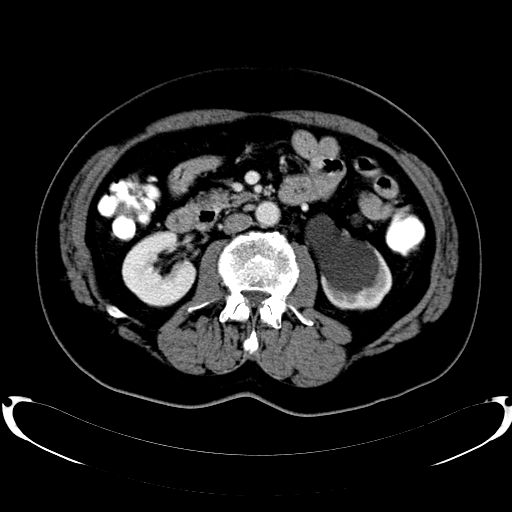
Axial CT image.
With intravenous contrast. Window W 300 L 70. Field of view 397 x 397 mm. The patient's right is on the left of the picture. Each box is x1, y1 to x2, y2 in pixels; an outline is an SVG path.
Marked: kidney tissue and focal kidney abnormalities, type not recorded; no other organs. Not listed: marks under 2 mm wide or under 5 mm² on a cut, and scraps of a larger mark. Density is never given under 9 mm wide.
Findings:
The right renal parenchyma is at x1=120 y1=231 x2=197 y2=308, cut through its mid portion. Left kidney tissue: x1=319 y1=249 x2=394 y2=311.
No focal abnormality is recorded in either kidney on this cut.